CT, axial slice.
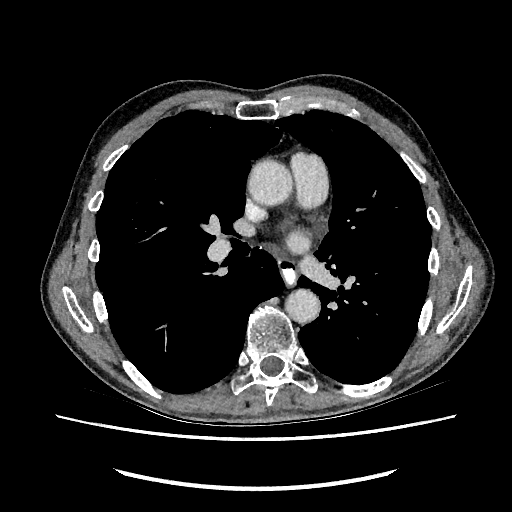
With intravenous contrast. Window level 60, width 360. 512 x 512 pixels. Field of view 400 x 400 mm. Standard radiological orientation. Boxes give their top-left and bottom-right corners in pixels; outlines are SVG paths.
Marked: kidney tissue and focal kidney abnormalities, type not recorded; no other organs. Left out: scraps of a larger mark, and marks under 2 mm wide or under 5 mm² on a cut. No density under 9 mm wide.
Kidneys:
No kidney is on this slice, which lies about 13 cm above the level of the kidneys.